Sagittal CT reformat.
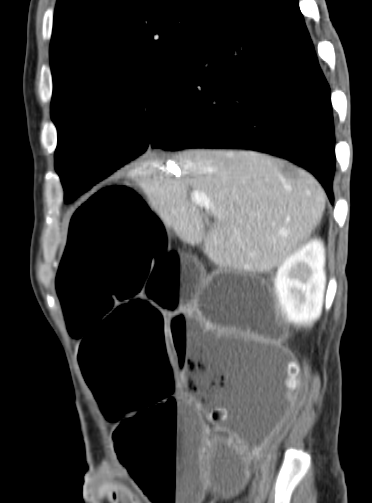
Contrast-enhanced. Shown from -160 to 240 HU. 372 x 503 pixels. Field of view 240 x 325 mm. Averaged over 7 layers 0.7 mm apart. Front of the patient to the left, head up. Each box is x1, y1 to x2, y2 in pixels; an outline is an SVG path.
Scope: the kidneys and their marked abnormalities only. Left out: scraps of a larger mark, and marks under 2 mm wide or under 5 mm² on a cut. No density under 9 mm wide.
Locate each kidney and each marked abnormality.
Right kidney tissue: outline M312 241L320 242L323 248L325 284L324 297L319 312L320 316L312 322L299 323L290 320L285 313L279 297L275 278L285 259L301 246Z.
The right kidney shows no marked focal abnormality here.